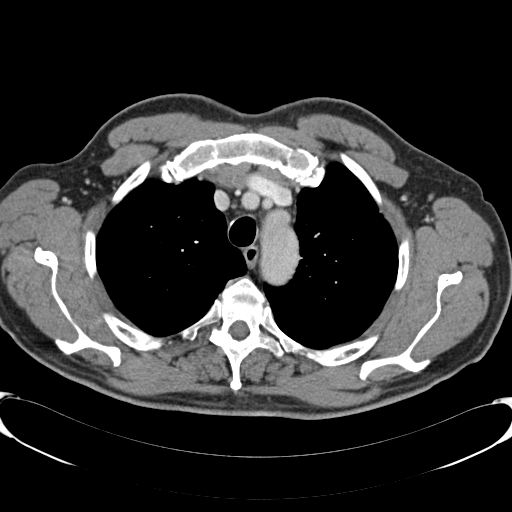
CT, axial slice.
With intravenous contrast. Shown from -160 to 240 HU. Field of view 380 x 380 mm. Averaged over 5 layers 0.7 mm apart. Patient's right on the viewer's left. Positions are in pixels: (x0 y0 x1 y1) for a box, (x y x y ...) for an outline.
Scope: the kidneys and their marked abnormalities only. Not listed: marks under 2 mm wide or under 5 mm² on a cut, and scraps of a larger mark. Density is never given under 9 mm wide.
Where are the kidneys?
The slice lies above the level of the kidneys, by roughly 23 cm; no kidney tissue is cut.
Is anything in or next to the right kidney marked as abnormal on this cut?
No.
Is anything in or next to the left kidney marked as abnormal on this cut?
No.